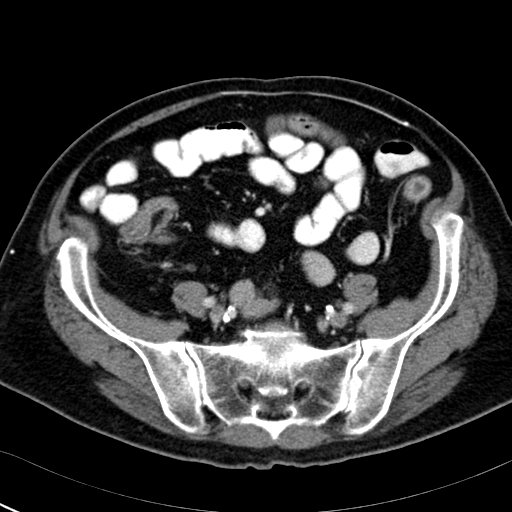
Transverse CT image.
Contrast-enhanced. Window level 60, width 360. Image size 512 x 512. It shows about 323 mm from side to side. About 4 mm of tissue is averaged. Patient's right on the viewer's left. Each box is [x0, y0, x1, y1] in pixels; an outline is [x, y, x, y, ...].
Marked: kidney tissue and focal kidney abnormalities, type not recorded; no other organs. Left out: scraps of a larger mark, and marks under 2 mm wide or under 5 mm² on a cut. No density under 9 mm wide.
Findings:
No kidney is on this slice, which lies about 7 cm below the level of the kidneys.